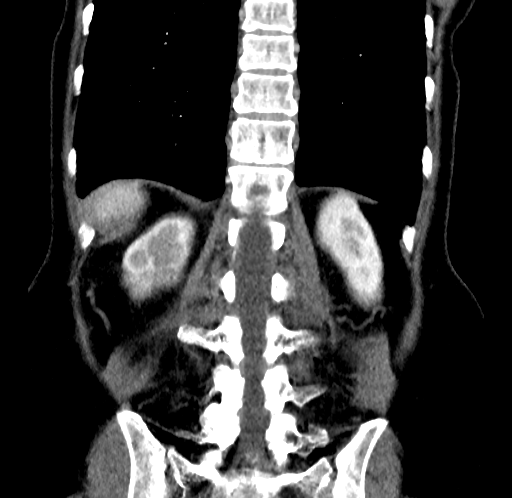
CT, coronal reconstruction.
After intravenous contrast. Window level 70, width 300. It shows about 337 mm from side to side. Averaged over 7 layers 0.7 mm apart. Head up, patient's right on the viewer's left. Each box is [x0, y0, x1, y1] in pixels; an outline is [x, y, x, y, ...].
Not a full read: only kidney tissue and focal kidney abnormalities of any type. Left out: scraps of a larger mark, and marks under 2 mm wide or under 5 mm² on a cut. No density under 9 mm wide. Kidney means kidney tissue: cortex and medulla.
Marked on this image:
Right kidney [121, 214, 196, 300]. Left kidney tissue: [316, 191, 385, 308].
No focal abnormality is recorded in either kidney on this cut.